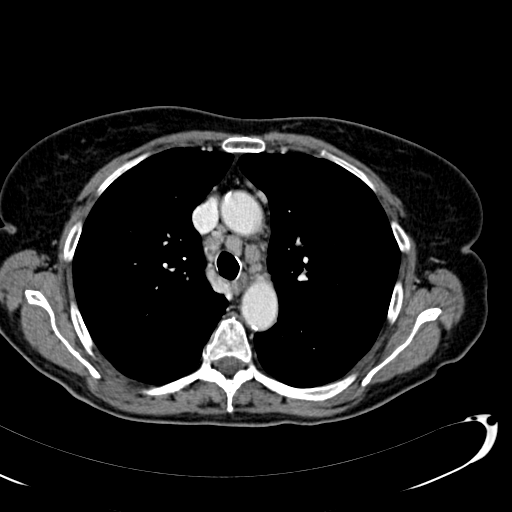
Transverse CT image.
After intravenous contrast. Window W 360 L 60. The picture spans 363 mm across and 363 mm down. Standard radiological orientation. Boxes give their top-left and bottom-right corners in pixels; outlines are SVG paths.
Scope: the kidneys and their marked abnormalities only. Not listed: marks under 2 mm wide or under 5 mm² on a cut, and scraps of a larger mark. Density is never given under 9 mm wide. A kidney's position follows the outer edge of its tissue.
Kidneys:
The slice lies above the level of the kidneys, by roughly 18 cm; no kidney tissue is cut.